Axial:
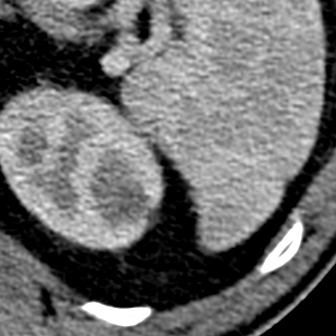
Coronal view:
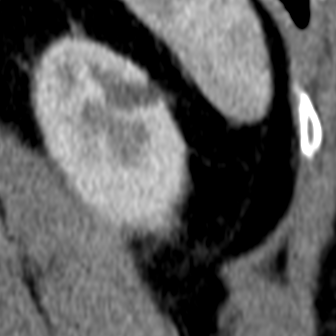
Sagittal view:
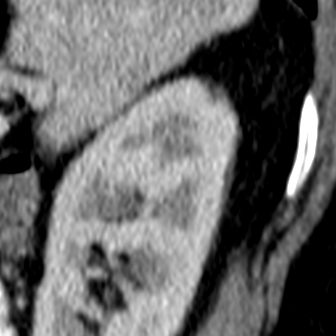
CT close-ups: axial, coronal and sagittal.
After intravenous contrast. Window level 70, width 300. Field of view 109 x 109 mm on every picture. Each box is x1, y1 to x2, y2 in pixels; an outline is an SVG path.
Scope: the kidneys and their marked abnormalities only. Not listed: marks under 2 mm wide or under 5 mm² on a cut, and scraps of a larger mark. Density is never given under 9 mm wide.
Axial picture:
The left renal parenchyma is at x1=0 y1=85 x2=168 y2=252, cut through its upper third.
Focal lesion of the left kidney, posterolateral part, 6 x 6 mm, at x1=146 y1=204 x2=168 y2=226.
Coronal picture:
Left kidney x1=30 y1=27 x2=190 y2=237.
Focal lesion of the left kidney, lateral upper third, at x1=146 y1=77 x2=167 y2=90.
Focal lesion of the left kidney, lateral upper third, at point (163, 95); marked on only a few slices.
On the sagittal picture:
Left kidney x1=28 y1=75 x2=242 y2=335 (partly outside the picture).
Left renal focal lesion, upper third, at x1=201 y1=77 x2=225 y2=90.
The focal lesion at x1=146 y1=204 x2=168 y2=226 (axial), x1=146 y1=77 x2=167 y2=90 (coronal) and x1=201 y1=77 x2=225 y2=90 (sagittal) is one and the same: left kidney, posterolateral upper third, axial size 6 x 6 mm.